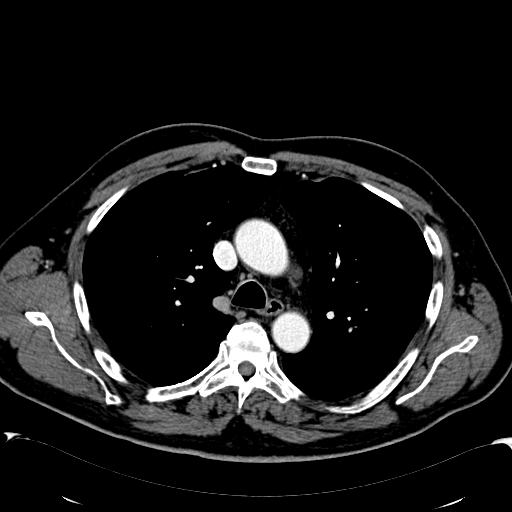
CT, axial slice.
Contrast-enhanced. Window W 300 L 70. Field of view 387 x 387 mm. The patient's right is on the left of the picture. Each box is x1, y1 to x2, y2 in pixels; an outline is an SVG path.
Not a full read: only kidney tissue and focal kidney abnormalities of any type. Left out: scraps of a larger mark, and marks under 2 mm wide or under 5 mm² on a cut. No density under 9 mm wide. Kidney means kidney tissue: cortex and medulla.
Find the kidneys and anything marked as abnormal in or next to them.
No kidney is on this slice, which lies about 17 cm above the level of the kidneys.